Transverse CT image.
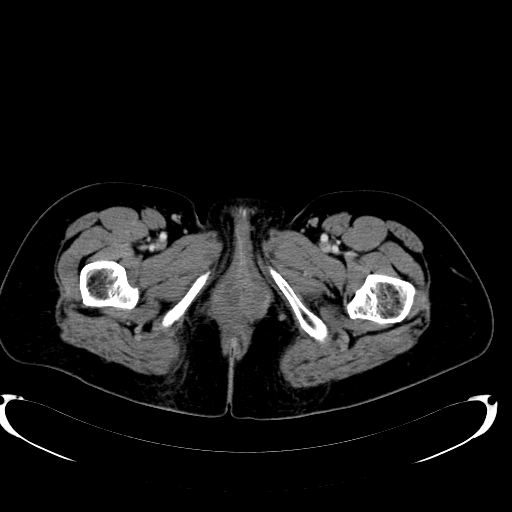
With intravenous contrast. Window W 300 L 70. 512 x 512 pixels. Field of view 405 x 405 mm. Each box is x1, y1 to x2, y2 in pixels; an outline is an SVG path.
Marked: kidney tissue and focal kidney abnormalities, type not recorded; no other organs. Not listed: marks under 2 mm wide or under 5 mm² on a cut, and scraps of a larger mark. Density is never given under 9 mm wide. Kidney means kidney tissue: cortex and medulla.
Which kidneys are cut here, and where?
This slice is about 24 cm below the level of the kidney and shows no kidney.
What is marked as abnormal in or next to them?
None.